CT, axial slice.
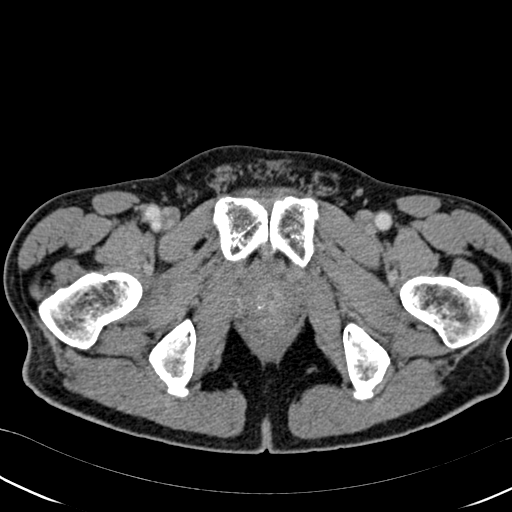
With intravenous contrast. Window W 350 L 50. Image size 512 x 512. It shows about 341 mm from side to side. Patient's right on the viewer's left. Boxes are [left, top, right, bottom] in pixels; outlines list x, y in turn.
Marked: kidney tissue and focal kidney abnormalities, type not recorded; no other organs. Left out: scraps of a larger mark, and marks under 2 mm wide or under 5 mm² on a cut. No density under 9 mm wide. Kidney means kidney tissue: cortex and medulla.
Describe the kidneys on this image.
This slice is roughly 21 cm below the level of the kidneys and shows no kidney.